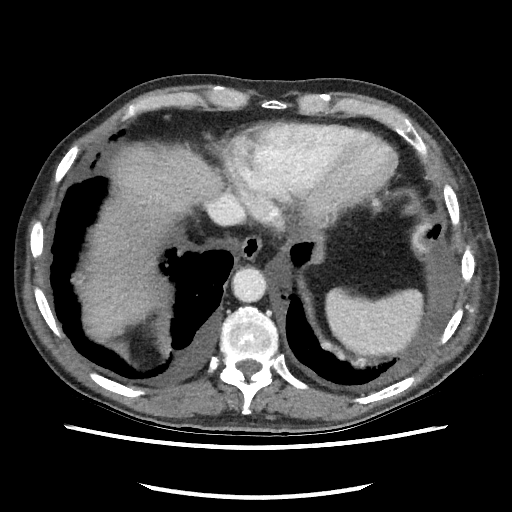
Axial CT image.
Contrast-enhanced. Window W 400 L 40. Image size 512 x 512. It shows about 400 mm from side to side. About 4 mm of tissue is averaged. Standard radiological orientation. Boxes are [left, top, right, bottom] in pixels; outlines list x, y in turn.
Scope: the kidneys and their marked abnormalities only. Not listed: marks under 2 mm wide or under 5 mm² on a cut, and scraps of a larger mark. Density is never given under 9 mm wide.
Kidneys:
The slice lies above the level of the kidneys, by about 3 cm; no kidney tissue is cut.